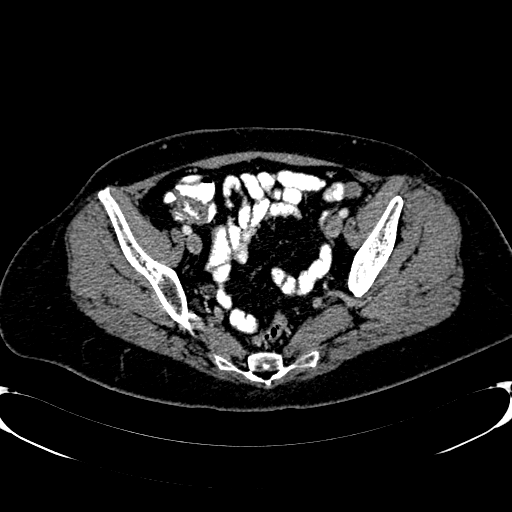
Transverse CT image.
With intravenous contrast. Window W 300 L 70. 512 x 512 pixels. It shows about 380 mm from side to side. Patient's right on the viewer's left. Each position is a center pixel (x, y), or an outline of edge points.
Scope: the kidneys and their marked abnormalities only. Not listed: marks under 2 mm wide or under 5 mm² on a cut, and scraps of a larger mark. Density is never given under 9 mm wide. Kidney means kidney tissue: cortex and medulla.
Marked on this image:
The slice lies below the level of the kidney, by roughly 10 cm; no kidney tissue is cut.